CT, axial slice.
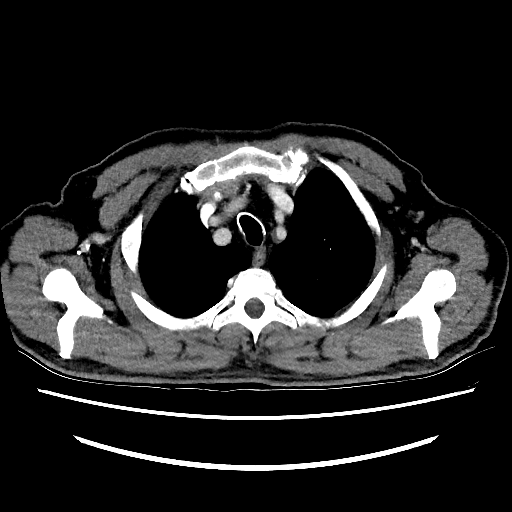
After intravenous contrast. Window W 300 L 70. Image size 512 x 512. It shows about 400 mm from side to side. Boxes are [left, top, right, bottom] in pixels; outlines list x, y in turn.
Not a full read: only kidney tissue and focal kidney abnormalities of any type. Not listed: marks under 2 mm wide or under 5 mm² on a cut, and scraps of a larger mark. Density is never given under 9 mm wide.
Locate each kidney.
This slice is roughly 21 cm above the level of the kidneys and shows no kidney.
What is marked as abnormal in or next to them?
None.